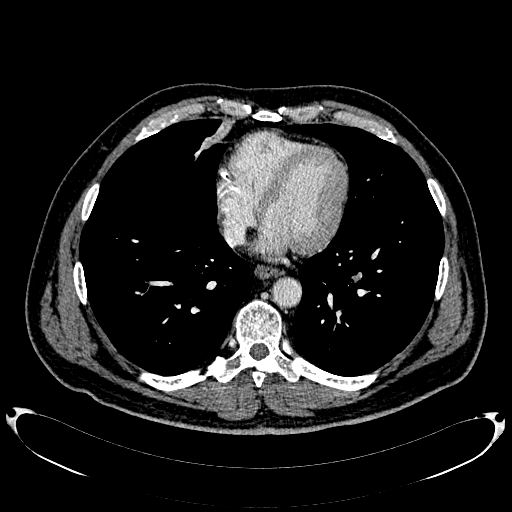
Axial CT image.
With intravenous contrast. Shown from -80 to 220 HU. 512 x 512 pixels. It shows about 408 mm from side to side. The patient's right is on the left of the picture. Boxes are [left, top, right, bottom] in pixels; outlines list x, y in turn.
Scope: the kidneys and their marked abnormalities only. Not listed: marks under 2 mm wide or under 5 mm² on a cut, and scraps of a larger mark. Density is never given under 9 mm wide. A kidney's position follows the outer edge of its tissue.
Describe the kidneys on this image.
No kidney is on this slice, which lies roughly 12 cm above the level of the kidneys.